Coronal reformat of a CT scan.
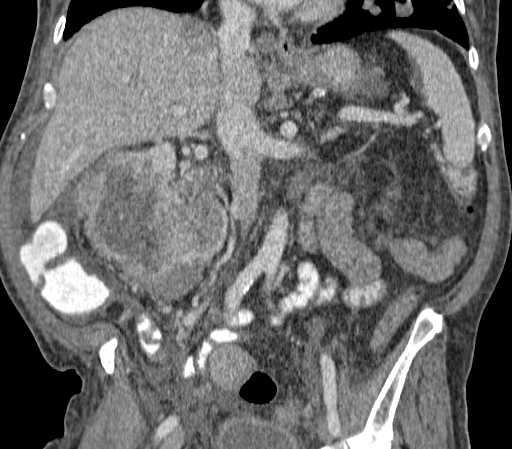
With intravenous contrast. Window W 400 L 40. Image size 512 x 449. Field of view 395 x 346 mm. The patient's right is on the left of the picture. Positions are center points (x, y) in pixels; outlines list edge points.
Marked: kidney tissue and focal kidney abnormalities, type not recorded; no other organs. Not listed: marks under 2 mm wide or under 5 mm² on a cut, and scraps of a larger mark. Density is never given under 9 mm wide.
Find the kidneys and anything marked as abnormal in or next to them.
Right kidney tissue: in two parts, outline (161, 142) (171, 142) (174, 146) (175, 165) (174, 169) (169, 175) (169, 177) (165, 177) (154, 164) (152, 164) (148, 161) (150, 158) (148, 156) (138, 152) (139, 149) (149, 150) and center (158, 298). No left kidney on this image.
| Finding | Site and notes | Size | Density | Location |
|---|---|---|---|---|
| focal lesion, right kidney | - | 12.4 x 10.3 cm | attenuation near 45 HU, similar to the adjacent parenchyma (60 HU) | outline (115, 152) (142, 152) (144, 154) (147, 154) (151, 158) (149, 160) (152, 163) (154, 163) (164, 175) (170, 177) (171, 180) (181, 189) (187, 189) (184, 193) (179, 194) (185, 195) (185, 206) (192, 206) (198, 200) (202, 200) (202, 197) (204, 196) (213, 196) (217, 200) (217, 203) (222, 205) (221, 210) (228, 222) (228, 229) (225, 232) (224, 245) (219, 253) (209, 260) (212, 266) (211, 268) (206, 270) (199, 278) (201, 281) (194, 286) (192, 290) (182, 297) (178, 297) (175, 299) (169, 299) (166, 297) (155, 298) (146, 293) (135, 293) (146, 292) (147, 291) (140, 290) (139, 286) (132, 286) (128, 282) (115, 280) (122, 273) (113, 264) (109, 262) (102, 262) (99, 260) (91, 260) (97, 259) (98, 257) (96, 253) (97, 252) (92, 247) (92, 241) (85, 233) (86, 229) (84, 227) (89, 217) (84, 214) (78, 213) (78, 202) (74, 200) (75, 196) (72, 194) (73, 189) (76, 189) (82, 184) (80, 182) (81, 177) (89, 175) (92, 172) (90, 169) (93, 167) (102, 167) |
| focal lesion, right kidney | - | 1.0 x 0.4 cm | - | center (158, 301) |